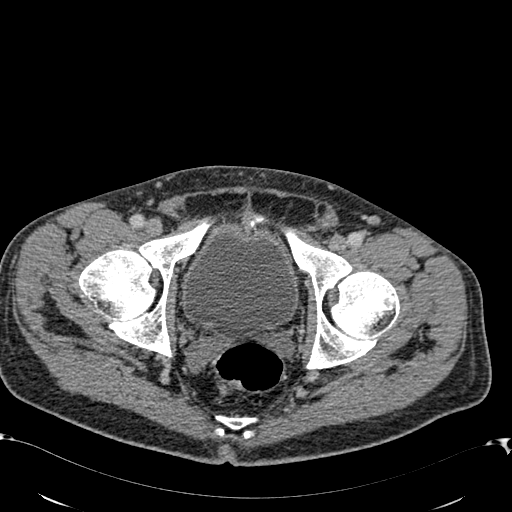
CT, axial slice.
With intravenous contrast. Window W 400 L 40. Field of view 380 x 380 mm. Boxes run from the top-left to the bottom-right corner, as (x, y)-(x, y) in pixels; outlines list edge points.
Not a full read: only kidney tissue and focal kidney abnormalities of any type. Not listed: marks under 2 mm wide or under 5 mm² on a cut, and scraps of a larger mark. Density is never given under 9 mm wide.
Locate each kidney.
No kidney is on this slice, which lies about 10 cm below the level of the kidneys.
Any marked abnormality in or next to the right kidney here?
No.
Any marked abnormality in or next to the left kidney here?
No.